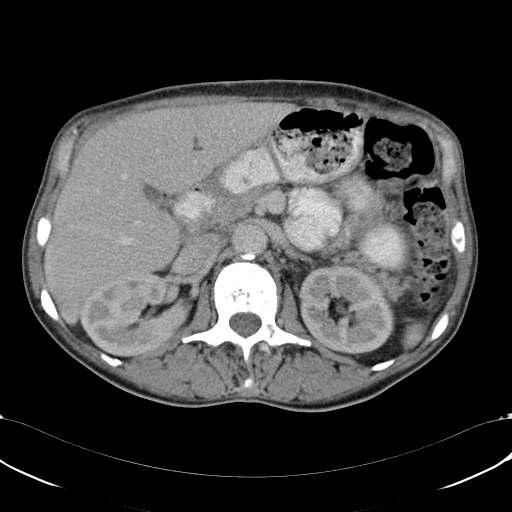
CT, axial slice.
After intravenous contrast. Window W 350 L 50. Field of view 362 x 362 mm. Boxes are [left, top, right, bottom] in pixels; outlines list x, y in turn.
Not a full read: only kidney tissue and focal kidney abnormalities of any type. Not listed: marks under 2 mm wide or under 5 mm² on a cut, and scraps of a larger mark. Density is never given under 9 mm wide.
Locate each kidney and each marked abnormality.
Right kidney tissue: outline [126, 272, 154, 275, 160, 277, 166, 283, 169, 284, 165, 298, 161, 304, 153, 305, 149, 303, 141, 312, 140, 317, 142, 319, 156, 319, 160, 315, 169, 310, 174, 304, 186, 306, 188, 308, 188, 318, 185, 323, 178, 329, 177, 332, 164, 345, 159, 348, 135, 356, 117, 356, 106, 352, 93, 342, 83, 325, 82, 308, 90, 294, 101, 284, 111, 278, 114, 278, 114, 276, 118, 276], cut through its interpolar region. Left kidney tissue: outline [332, 266, 351, 267, 368, 274, 375, 281, 388, 303, 393, 315, 392, 331, 386, 341, 373, 352, 348, 353, 332, 350, 320, 344, 307, 329, 301, 316, 301, 285, 313, 272, 319, 270, 320, 268, 328, 268].
No abnormality is recorded in the right kidney on this cut.